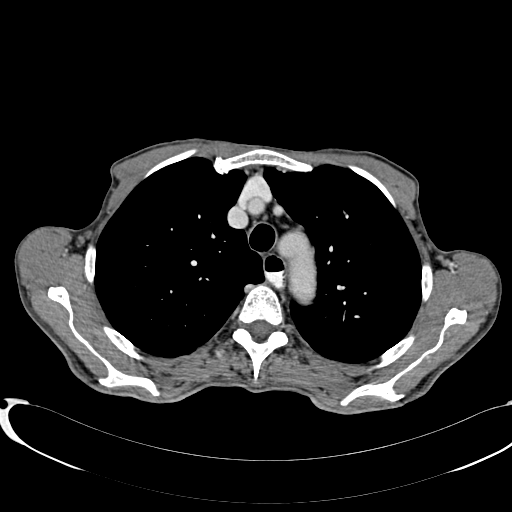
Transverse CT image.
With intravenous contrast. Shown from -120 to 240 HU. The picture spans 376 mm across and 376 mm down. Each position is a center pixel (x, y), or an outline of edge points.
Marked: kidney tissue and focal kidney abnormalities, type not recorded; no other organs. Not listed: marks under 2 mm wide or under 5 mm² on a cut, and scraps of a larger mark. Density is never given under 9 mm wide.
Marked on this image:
This slice is roughly 20 cm above the level of the kidneys and shows no kidney.